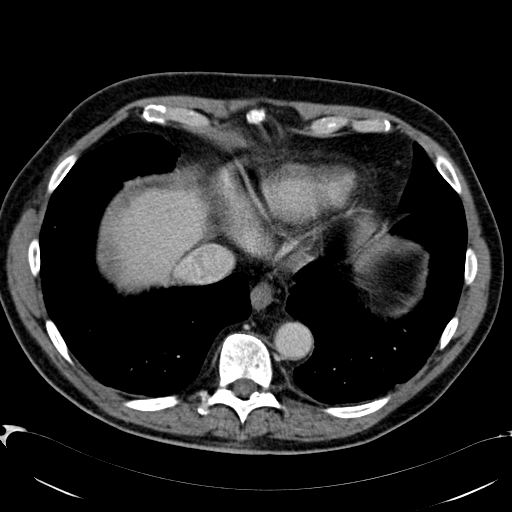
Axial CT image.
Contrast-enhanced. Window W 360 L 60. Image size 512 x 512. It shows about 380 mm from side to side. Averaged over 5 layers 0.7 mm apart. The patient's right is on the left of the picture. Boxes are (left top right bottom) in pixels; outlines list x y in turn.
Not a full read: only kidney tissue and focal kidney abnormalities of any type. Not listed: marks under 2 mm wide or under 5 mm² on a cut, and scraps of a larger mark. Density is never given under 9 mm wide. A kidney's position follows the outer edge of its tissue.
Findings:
This slice is about 6 cm above the level of the kidney and shows no kidney.